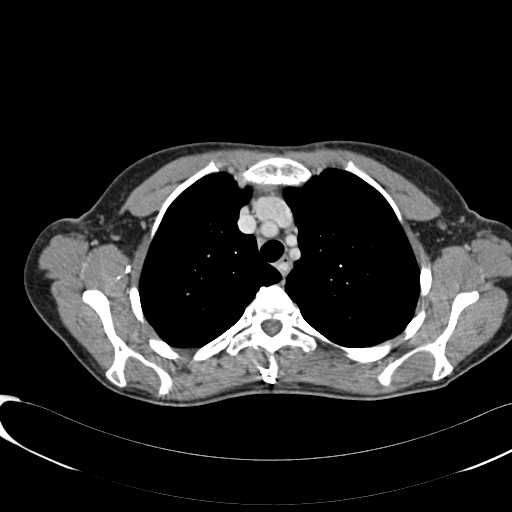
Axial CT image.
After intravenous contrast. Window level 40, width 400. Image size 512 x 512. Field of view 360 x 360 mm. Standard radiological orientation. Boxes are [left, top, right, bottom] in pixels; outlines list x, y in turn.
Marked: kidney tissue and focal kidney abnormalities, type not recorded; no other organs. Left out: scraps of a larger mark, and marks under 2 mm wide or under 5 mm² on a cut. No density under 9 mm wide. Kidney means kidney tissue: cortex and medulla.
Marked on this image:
This slice is roughly 20 cm above the level of the kidneys and shows no kidney.